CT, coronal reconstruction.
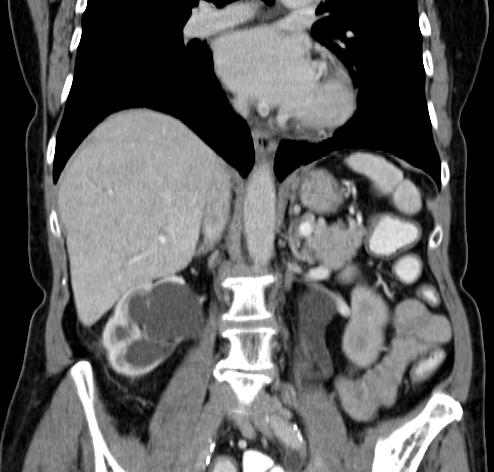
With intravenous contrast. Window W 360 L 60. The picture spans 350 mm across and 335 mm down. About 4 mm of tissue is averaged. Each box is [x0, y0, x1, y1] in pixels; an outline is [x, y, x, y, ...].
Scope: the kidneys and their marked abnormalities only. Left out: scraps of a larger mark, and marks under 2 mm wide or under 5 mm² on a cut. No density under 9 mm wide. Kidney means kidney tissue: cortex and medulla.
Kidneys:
Right kidney [100, 282, 162, 378]. The left renal parenchyma is at [340, 283, 391, 370].
Lesion of the left kidney, at [349, 364, 359, 376]; only its edge is cut here.
No focal abnormality is marked in the right kidney on this image.